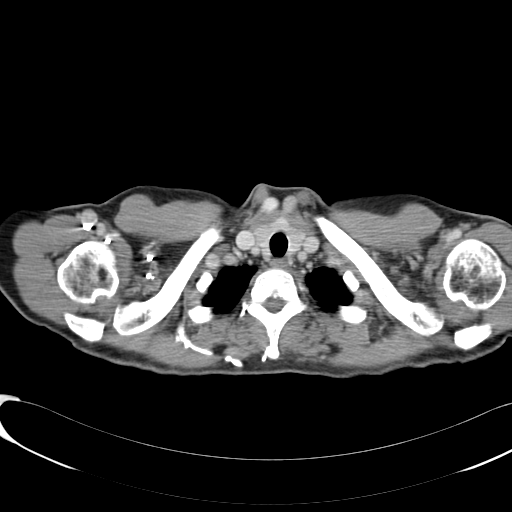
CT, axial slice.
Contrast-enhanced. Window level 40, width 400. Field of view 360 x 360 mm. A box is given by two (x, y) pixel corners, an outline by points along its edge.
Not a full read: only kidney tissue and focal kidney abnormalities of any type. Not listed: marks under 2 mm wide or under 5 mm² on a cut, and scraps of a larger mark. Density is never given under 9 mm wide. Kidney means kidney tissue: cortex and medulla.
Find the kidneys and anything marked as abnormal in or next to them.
No kidney is on this slice, which lies about 24 cm above the level of the kidneys.